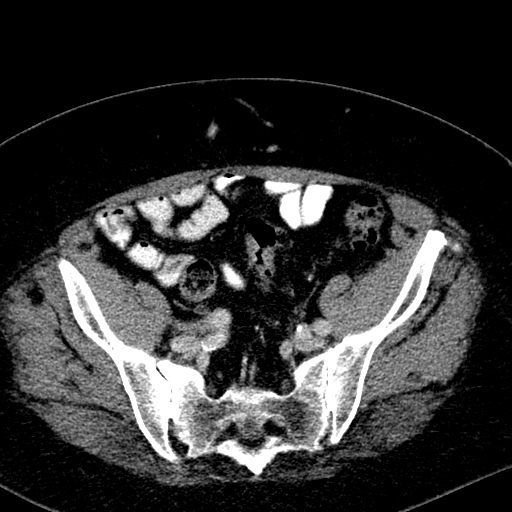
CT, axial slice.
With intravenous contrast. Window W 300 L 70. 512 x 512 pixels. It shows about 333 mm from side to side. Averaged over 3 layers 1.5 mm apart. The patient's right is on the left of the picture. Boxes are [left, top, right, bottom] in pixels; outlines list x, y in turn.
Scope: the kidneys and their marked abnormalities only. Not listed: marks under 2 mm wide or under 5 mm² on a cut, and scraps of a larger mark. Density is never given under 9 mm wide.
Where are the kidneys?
No kidney is on this slice, which lies roughly 9 cm below the level of the kidneys.
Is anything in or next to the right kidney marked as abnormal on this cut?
No.
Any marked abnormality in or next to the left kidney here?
No.